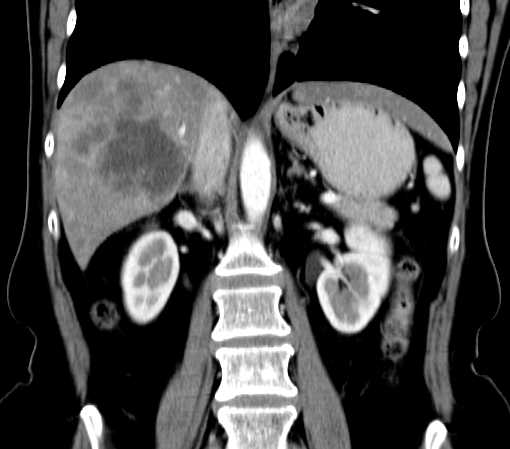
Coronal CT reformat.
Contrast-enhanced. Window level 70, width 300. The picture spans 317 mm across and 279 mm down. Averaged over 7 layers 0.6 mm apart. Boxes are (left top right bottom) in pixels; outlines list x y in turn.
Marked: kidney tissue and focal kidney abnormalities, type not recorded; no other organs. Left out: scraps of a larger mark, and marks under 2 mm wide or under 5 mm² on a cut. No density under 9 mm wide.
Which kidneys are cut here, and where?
The right renal parenchyma is at (119 228 182 325). Left kidney (315 225 393 335).
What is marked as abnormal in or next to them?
No focal abnormality is marked in either kidney on this image.